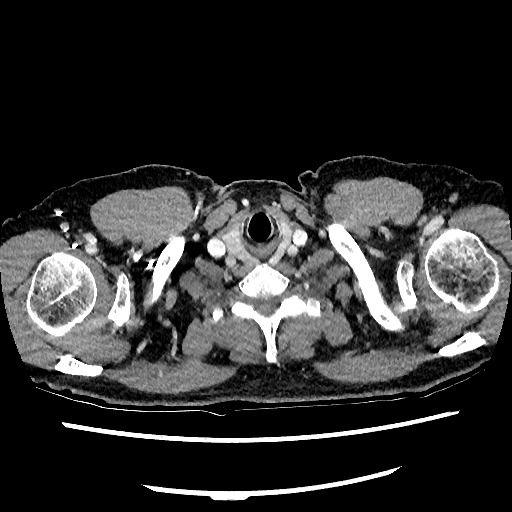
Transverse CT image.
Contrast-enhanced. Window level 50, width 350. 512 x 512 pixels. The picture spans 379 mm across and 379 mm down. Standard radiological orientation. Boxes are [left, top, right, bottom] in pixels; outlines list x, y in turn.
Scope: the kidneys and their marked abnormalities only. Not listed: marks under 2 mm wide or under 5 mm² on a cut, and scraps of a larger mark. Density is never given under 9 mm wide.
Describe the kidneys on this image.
This slice is about 30 cm above the level of the kidneys and shows no kidney.